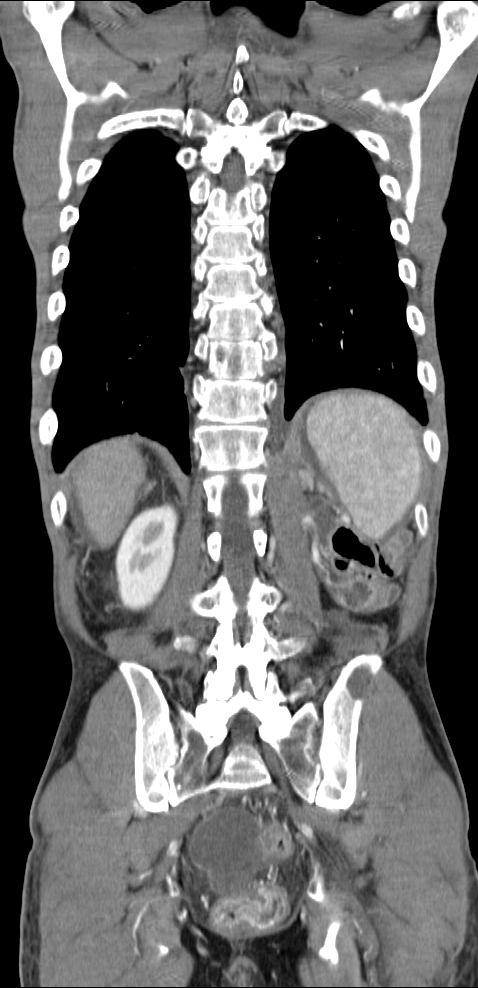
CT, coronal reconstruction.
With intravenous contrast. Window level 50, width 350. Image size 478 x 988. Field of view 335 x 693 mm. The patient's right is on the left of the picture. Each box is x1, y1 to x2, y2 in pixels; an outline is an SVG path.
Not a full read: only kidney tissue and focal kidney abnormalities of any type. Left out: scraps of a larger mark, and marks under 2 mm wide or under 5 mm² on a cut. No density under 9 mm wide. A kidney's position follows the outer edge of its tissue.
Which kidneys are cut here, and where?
Right kidney x1=114 y1=505 x2=178 y2=612. The left kidney is not seen on this cut.
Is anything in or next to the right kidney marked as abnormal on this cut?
No. No focal abnormality is marked in the right kidney on this image.
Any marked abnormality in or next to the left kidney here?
No.